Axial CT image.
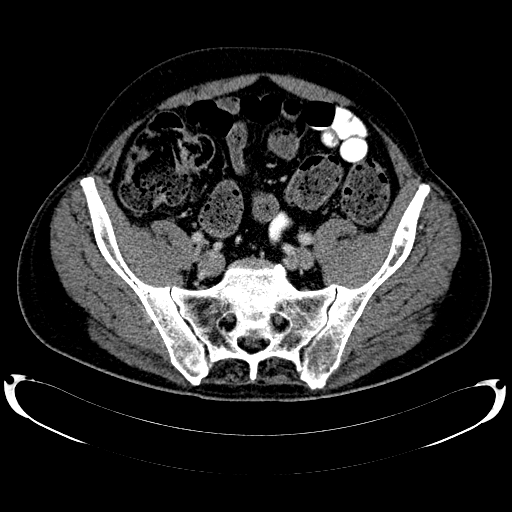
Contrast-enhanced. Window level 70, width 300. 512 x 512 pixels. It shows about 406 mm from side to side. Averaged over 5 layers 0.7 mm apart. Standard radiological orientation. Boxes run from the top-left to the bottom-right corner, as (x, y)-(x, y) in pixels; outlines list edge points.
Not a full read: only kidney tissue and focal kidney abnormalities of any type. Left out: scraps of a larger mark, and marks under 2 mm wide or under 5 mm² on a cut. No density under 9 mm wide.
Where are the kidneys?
No kidney is on this slice, which lies about 9 cm below the level of the kidneys.
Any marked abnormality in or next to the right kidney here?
No.
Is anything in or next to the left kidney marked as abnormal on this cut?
No.